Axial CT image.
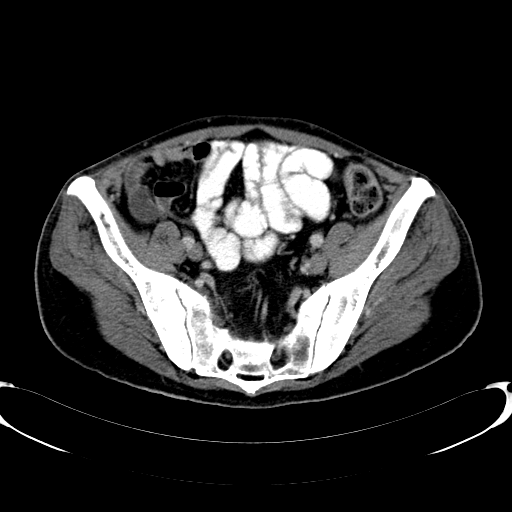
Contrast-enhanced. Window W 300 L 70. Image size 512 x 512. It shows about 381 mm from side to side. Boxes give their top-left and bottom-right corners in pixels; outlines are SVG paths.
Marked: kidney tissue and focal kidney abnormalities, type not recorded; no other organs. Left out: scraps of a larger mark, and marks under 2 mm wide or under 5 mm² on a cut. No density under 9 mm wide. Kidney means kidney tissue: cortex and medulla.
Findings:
This slice is roughly 12 cm below the level of the kidneys and shows no kidney.